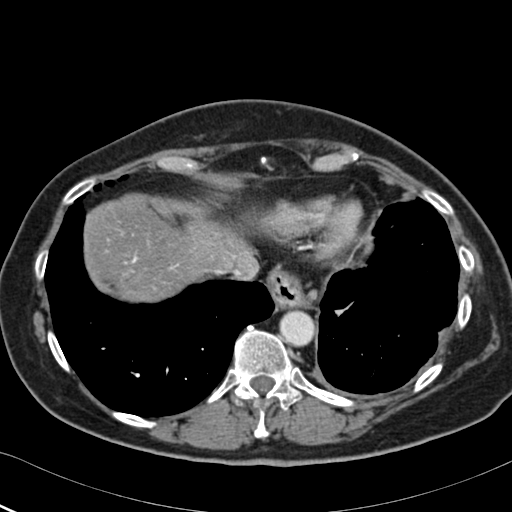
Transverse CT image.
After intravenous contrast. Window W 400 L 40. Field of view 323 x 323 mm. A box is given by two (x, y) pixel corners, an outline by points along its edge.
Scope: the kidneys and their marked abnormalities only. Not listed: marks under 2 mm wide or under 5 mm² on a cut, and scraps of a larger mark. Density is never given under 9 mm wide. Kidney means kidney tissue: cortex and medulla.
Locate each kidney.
No kidney is on this slice, which lies about 5 cm above the level of the kidneys.
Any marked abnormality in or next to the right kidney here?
No.
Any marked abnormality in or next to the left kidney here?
No.